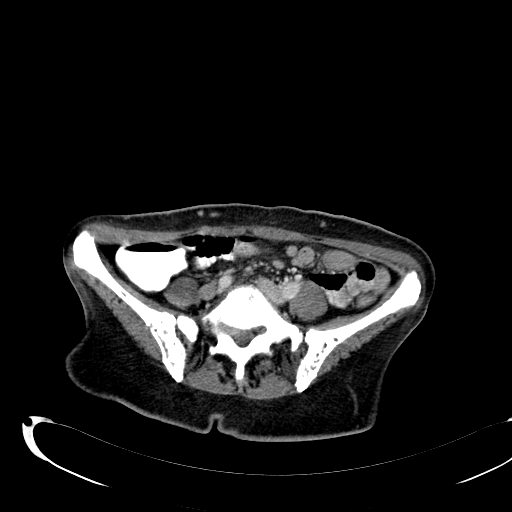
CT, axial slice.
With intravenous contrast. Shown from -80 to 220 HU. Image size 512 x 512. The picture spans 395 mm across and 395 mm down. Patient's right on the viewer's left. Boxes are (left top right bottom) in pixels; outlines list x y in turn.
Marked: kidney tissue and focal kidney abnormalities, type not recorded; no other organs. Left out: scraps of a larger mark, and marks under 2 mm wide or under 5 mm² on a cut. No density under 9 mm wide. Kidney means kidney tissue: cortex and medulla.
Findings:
The slice lies below the level of the kidneys, by less than 3 cm; no kidney tissue is cut.